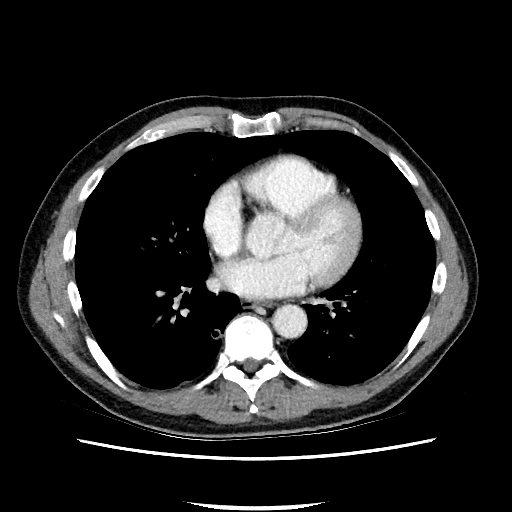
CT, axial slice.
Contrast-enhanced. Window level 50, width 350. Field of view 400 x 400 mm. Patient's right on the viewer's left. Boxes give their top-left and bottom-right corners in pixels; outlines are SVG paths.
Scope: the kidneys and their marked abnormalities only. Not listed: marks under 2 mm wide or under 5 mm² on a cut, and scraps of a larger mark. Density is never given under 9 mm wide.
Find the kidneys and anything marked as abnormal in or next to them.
This slice is roughly 10 cm above the level of the kidneys and shows no kidney.